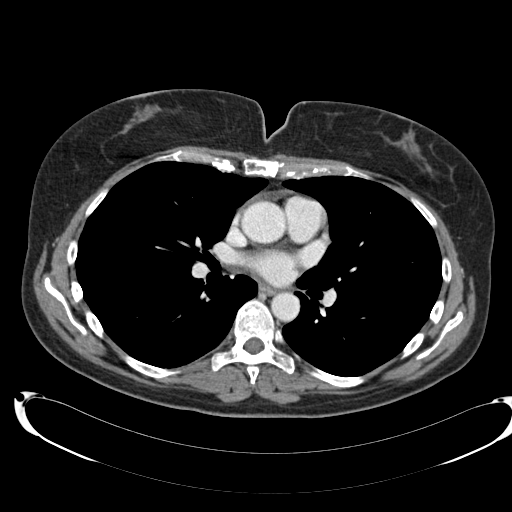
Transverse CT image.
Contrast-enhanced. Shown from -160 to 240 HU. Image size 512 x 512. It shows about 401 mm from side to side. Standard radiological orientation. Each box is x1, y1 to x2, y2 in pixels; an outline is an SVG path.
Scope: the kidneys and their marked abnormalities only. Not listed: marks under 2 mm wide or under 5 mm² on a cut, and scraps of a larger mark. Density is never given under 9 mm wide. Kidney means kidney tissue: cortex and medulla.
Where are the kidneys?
The slice lies above the level of the kidneys, by about 14 cm; no kidney tissue is cut.
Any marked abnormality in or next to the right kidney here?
No.
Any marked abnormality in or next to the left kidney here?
No.